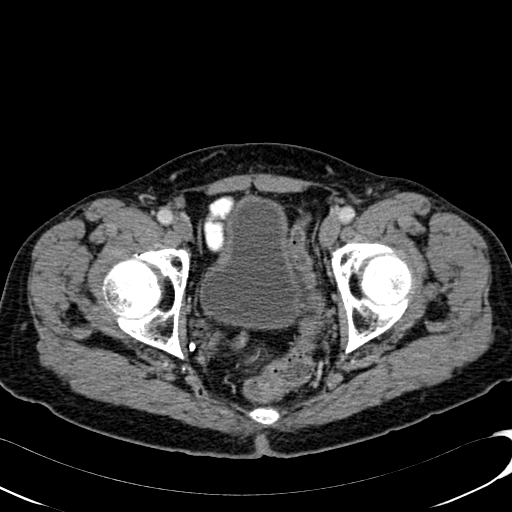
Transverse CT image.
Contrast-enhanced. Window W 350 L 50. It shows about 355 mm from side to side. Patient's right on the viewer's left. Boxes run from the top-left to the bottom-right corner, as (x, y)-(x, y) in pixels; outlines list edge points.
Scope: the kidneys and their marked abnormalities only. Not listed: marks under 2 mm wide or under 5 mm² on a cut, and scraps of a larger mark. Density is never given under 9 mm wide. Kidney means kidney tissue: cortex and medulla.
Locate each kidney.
The slice lies below the level of the kidneys, by about 15 cm; no kidney tissue is cut.
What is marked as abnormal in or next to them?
None.